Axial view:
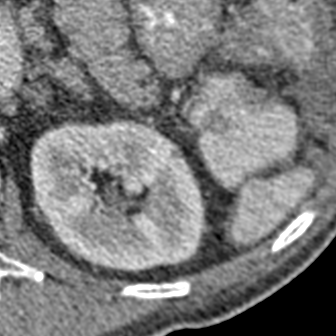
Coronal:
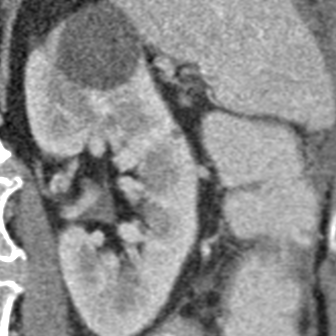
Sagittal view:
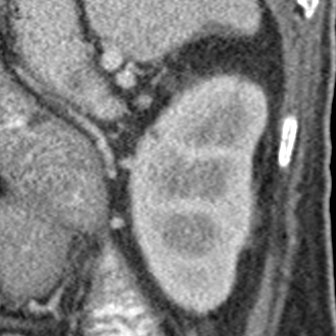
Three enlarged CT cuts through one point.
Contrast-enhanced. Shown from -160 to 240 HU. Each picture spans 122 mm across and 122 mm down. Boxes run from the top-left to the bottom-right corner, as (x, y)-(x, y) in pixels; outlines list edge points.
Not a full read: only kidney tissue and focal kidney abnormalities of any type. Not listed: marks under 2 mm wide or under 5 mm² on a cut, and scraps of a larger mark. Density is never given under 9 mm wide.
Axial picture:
Left kidney tissue: outline (126, 121) (148, 125) (172, 141) (175, 147) (170, 150) (170, 156) (173, 159) (184, 158) (192, 173) (205, 212) (205, 232) (204, 234) (201, 234) (198, 247) (194, 255) (184, 263) (180, 263) (178, 265) (161, 265) (159, 267) (143, 269) (141, 271) (119, 271) (117, 269) (107, 269) (99, 265) (89, 263) (71, 253) (50, 232) (44, 220) (44, 214) (36, 198) (36, 186) (31, 173) (31, 155) (36, 143) (44, 135) (58, 127) (98, 128) (104, 126) (107, 122).
6 x 5 mm lesion of the left kidney, anterolateral part, at (168, 145)-(186, 161).
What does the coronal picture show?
Left kidney tissue: outline (57, 26) (61, 28) (56, 42) (57, 59) (55, 67) (71, 84) (74, 85) (92, 90) (109, 90) (122, 86) (134, 76) (142, 53) (153, 77) (177, 123) (177, 128) (174, 129) (172, 132) (184, 137) (199, 167) (198, 234) (195, 244) (177, 277) (172, 293) (166, 304) (152, 322) (135, 335) (96, 335) (93, 334) (83, 323) (78, 311) (74, 307) (64, 278) (59, 251) (59, 241) (64, 230) (70, 226) (81, 227) (90, 233) (103, 238) (104, 244) (101, 248) (101, 251) (104, 254) (112, 255) (121, 268) (128, 268) (131, 265) (131, 261) (127, 251) (127, 239) (132, 237) (138, 230) (133, 226) (142, 217) (142, 207) (139, 203) (131, 200) (128, 196) (128, 191) (133, 187) (133, 183) (139, 177) (136, 171) (130, 166) (119, 165) (110, 145) (106, 144) (101, 147) (87, 145) (81, 150) (78, 156) (70, 160) (58, 161) (43, 154) (36, 137) (29, 127) (26, 106) (27, 88) (25, 69) (33, 52).
The left kidney has a lesion of 33 x 32 mm, upper pole, at (53, 3)-(143, 92).
Left renal lesion, at (168, 126)-(185, 137); smaller than 5 mm in this plane.
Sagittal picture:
Left kidney tissue: outline (222, 78) (246, 80) (262, 90) (266, 101) (266, 118) (268, 126) (260, 136) (255, 148) (253, 159) (253, 226) (250, 231) (246, 248) (237, 267) (231, 293) (216, 309) (205, 315) (197, 315) (170, 300) (160, 290) (148, 268) (143, 257) (141, 247) (134, 236) (134, 222) (131, 208) (131, 177) (128, 170) (128, 163) (134, 156) (136, 148) (143, 138) (147, 134) (155, 134) (158, 131) (154, 124) (174, 99) (210, 80) (218, 80).
Lesion of the left kidney, at (146, 126)-(161, 137); smaller than 5 mm in this plane.
The lesion at (168, 145)-(186, 161) (axial), (168, 126)-(185, 137) (coronal) and (146, 126)-(161, 137) (sagittal) is one and the same: left kidney, anterolateral interpolar region, axial size 6 x 5 mm.